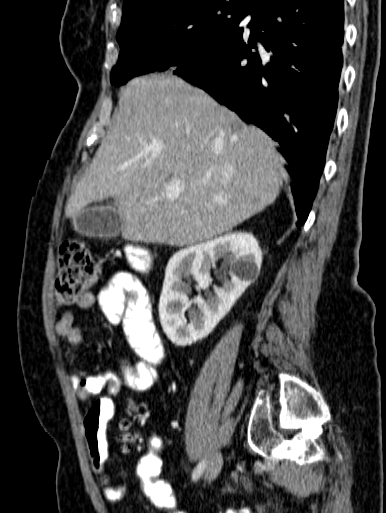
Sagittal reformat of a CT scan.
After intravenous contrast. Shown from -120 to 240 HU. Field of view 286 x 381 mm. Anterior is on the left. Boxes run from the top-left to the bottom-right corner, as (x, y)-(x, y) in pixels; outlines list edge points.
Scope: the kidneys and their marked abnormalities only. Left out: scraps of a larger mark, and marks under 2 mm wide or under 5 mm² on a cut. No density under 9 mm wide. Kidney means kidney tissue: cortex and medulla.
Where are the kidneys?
Right kidney tissue: outline (231, 230) (244, 230) (258, 239) (262, 253) (261, 269) (259, 271) (255, 262) (249, 259) (239, 259) (231, 267) (224, 267) (222, 261) (217, 261) (214, 266) (215, 268) (210, 270) (210, 275) (207, 282) (208, 285) (206, 287) (197, 289) (197, 282) (193, 279) (188, 279) (186, 284) (192, 287) (191, 291) (187, 293) (188, 309) (197, 309) (202, 299) (207, 299) (210, 297) (214, 293) (214, 289) (216, 287) (221, 287) (223, 285) (222, 283) (230, 271) (239, 279) (243, 279) (245, 281) (251, 281) (254, 279) (255, 281) (249, 285) (249, 287) (243, 293) (243, 295) (227, 312) (207, 337) (198, 340) (185, 348) (179, 348) (170, 339) (163, 329) (159, 315) (160, 295) (162, 292) (166, 276) (167, 265) (170, 261) (169, 259) (174, 253) (186, 247) (209, 240).
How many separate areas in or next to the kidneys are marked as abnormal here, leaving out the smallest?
One.
- 21 by 16 mm lesion of the right kidney, posterior part, at (229, 258)-(259, 282); attenuation near 10 HU, near water density, darker than the nearby kidney tissue (about 125 HU).